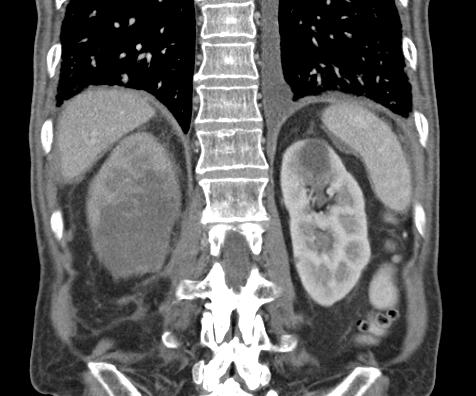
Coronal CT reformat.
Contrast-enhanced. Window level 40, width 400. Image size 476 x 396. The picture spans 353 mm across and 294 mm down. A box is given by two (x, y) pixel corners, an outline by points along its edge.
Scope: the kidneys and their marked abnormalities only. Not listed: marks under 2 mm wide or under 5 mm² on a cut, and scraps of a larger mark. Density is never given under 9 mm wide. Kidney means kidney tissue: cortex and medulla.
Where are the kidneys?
Right kidney tissue: in two parts, outline (134, 135) (146, 135) (155, 139) (155, 143) (171, 157) (178, 172) (178, 180) (181, 191) (172, 191) (159, 188) (144, 192) (127, 193) (105, 201) (102, 204) (98, 222) (98, 230) (104, 242) (104, 251) (100, 255) (99, 245) (92, 239) (93, 228) (86, 213) (89, 200) (88, 189) (95, 183) (95, 179) (99, 171) (115, 149) (123, 141) and (116, 264)-(157, 277). Left kidney tissue: outline (305, 139) (307, 140) (301, 150) (299, 157) (299, 166) (296, 169) (297, 172) (300, 175) (316, 176) (324, 173) (329, 168) (329, 150) (324, 143) (325, 142) (332, 147) (350, 175) (355, 179) (364, 197) (365, 212) (367, 219) (367, 237) (369, 239) (371, 248) (371, 257) (362, 272) (359, 281) (354, 288) (346, 297) (336, 302) (330, 307) (322, 306) (314, 301) (304, 289) (296, 266) (299, 259) (295, 257) (293, 253) (291, 230) (289, 227) (289, 214) (285, 207) (283, 199) (280, 174) (281, 160) (283, 154) (289, 146).
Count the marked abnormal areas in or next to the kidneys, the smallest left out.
Three.
The right kidney has a focal lesion of 78 x 62 mm, outline (157, 188) (164, 188) (180, 192) (180, 202) (171, 213) (175, 216) (175, 220) (173, 223) (172, 233) (168, 241) (170, 249) (165, 257) (165, 260) (155, 266) (146, 266) (137, 270) (129, 271) (118, 271) (104, 265) (104, 262) (101, 259) (104, 250) (104, 244) (97, 227) (99, 220) (99, 212) (102, 203) (104, 201) (126, 193) (142, 192); average density 30 HU.
Focal lesion of the left kidney, medial part, 5 x 4 mm, at (292, 256)-(300, 265).
Focal lesion of the left kidney, upper pole, 30 x 26 mm, at (295, 138)-(330, 177); mean about 10 HU, hypodense to the adjacent parenchyma (90 HU).